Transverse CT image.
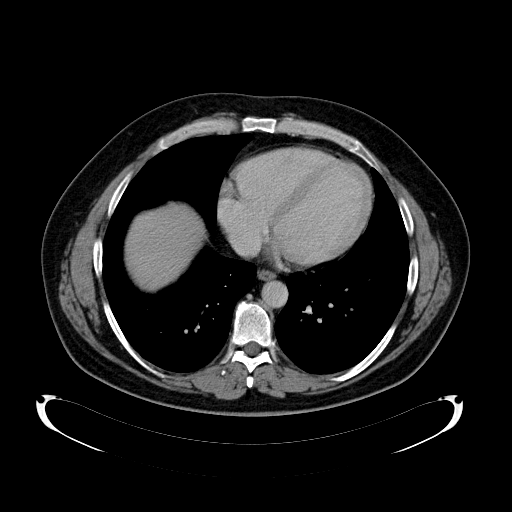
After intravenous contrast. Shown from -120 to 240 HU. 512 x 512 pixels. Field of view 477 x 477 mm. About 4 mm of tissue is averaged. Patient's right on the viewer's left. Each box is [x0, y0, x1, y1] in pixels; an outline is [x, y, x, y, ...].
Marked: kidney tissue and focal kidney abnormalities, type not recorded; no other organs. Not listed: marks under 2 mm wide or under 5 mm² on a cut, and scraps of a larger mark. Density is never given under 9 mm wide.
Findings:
No kidney is on this slice, which lies about 9 cm above the level of the kidneys.